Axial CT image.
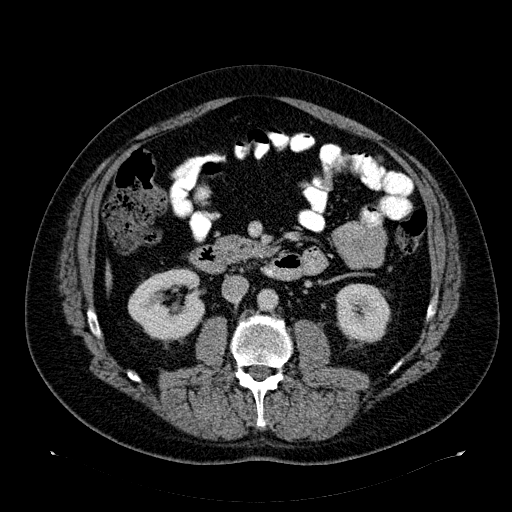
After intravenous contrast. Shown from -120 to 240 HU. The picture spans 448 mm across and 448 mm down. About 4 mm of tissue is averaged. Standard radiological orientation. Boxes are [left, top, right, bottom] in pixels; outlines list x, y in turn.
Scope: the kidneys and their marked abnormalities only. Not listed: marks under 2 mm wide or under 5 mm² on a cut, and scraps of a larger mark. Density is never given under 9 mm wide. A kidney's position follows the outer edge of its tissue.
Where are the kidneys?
Right kidney tissue: outline [171, 270, 186, 270, 191, 272, 197, 279, 200, 279, 197, 280, 196, 286, 193, 287, 179, 285, 173, 286, 163, 290, 160, 293, 160, 303, 163, 306, 163, 308, 174, 314, 180, 312, 185, 305, 188, 296, 197, 289, 199, 299, 204, 303, 205, 313, 192, 331, 189, 332, 187, 335, 174, 339, 161, 339, 153, 336, 141, 322, 136, 321, 131, 314, 129, 314, 128, 303, 137, 287, 141, 285, 144, 281, 148, 280, 154, 275]; the slice crosses its middle third. Left kidney tissue: outline [353, 284, 371, 285, 373, 289, 375, 289, 385, 297, 390, 307, 390, 321, 383, 333, 375, 341, 364, 341, 350, 336, 344, 332, 340, 326, 338, 319, 338, 295, 344, 288, 352, 286]; the slice crosses its lower third.
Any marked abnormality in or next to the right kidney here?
No. No focal abnormality is marked in the right kidney on this image.
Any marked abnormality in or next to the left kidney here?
No. The left kidney shows no marked lesion here.